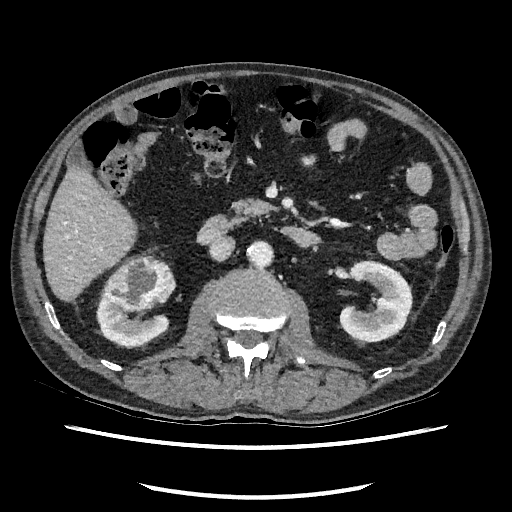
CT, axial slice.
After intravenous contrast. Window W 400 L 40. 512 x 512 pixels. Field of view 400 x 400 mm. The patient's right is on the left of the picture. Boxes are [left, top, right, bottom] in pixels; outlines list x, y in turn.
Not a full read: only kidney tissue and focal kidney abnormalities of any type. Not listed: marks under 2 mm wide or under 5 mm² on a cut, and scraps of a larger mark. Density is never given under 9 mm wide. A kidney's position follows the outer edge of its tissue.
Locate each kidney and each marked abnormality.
Right kidney tissue: outline [135, 258, 152, 258, 154, 260, 163, 262, 173, 272, 176, 280, 176, 286, 174, 293, 168, 301, 159, 302, 150, 307, 134, 312, 129, 316, 129, 320, 131, 322, 143, 322, 147, 319, 153, 318, 156, 315, 166, 313, 169, 315, 171, 319, 171, 327, 166, 333, 162, 334, 146, 344, 140, 346, 123, 346, 109, 339, 102, 332, 102, 328, 98, 319, 98, 310, 104, 289, 112, 276, 126, 261]. Left kidney tissue: outline [361, 261, 379, 262, 380, 264, 383, 264, 391, 269, 396, 270, 403, 276, 403, 278, 406, 280, 408, 286, 411, 289, 411, 311, 407, 317, 406, 323, 404, 324, 403, 328, 392, 337, 379, 340, 378, 342, 364, 342, 363, 340, 353, 338, 343, 329, 342, 325, 340, 324, 340, 312, 344, 308, 352, 306, 355, 307, 357, 311, 371, 312, 376, 309, 376, 303, 378, 302, 381, 296, 381, 293, 378, 288, 376, 288, 374, 285, 367, 282, 366, 280, 352, 278, 351, 274, 349, 273, 353, 265], cut through its interpolar region.
3.8 x 3.1 cm focal abnormality of the right kidney, anterior part, outline [140, 262, 143, 262, 147, 270, 153, 271, 155, 274, 157, 274, 156, 276, 157, 280, 154, 288, 142, 294, 138, 305, 134, 305, 116, 295, 113, 295, 112, 291, 115, 289, 119, 289, 122, 294, 124, 294, 129, 291, 128, 285, 126, 283, 128, 270, 133, 263]; mean about 25 HU, darker than the nearby kidney tissue (about 140 HU).
No focal abnormality is recorded in the left kidney on this cut.